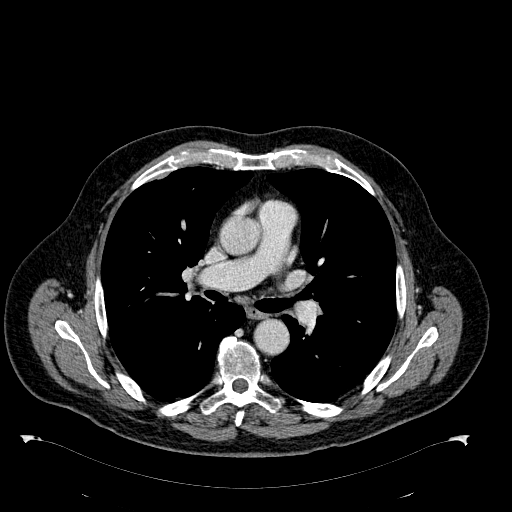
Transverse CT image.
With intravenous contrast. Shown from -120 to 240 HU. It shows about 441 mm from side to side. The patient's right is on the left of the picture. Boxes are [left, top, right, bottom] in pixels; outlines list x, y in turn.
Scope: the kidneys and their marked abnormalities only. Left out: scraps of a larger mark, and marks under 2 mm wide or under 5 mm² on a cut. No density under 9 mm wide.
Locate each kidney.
The slice lies above the level of the kidneys, by roughly 12 cm; no kidney tissue is cut.
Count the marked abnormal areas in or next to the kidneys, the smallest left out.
None.